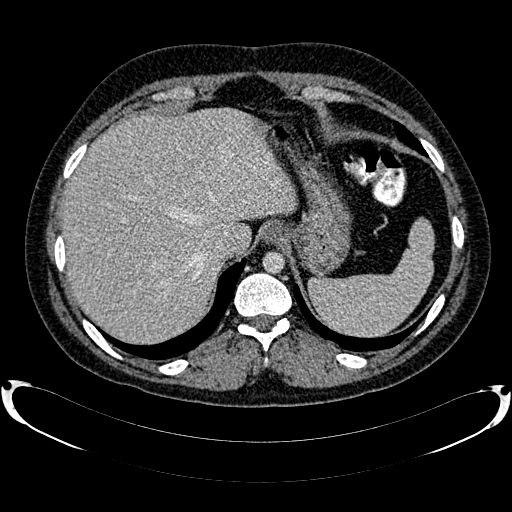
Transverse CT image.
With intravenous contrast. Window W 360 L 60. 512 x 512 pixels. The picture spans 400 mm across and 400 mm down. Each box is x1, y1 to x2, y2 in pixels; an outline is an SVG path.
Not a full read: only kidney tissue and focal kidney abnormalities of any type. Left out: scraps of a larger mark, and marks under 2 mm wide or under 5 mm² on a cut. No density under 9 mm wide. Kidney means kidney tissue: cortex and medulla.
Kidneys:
No kidney is on this slice, which lies about 5 cm above the level of the kidneys.